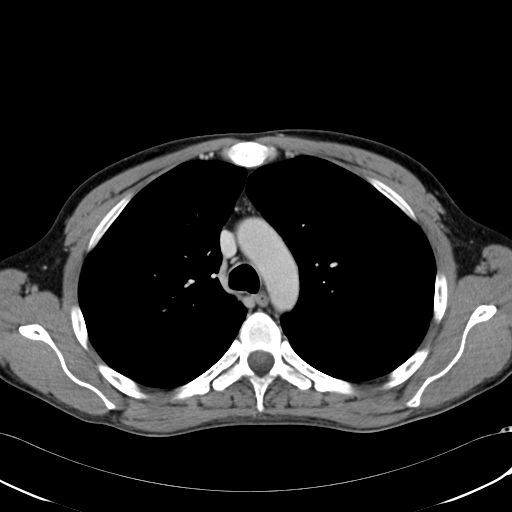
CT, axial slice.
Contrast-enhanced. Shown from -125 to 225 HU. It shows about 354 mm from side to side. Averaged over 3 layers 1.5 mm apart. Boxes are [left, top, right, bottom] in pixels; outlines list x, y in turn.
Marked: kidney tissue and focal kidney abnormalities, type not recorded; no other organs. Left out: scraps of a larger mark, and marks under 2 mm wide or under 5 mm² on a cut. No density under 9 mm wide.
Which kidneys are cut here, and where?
No kidney is on this slice, which lies about 21 cm above the level of the kidneys.
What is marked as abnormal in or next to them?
None.